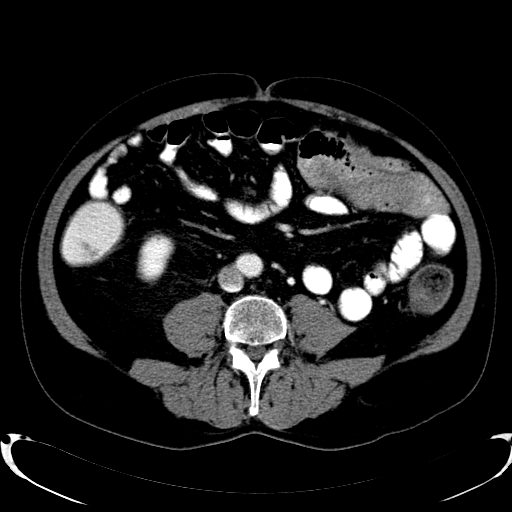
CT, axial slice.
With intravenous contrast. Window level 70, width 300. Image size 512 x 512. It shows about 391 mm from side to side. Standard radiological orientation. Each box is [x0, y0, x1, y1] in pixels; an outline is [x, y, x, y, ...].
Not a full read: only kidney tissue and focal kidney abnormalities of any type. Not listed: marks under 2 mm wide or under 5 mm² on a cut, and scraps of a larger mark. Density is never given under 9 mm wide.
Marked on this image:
Right kidney tissue: [138, 234, 175, 281]; the slice crosses its lower pole. The left kidney is not seen on this cut.